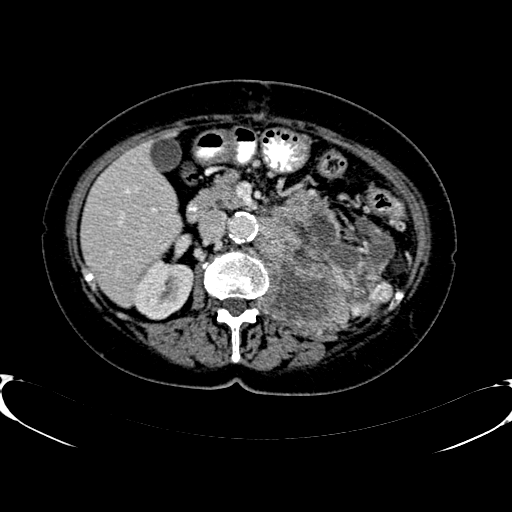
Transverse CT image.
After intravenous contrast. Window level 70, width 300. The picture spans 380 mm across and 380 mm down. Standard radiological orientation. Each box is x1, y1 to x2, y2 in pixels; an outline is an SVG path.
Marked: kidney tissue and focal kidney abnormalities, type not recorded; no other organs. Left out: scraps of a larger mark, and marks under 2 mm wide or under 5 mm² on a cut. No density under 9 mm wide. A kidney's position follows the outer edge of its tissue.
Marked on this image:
Right kidney tissue: outline M158 261H163L167 264L186 265L193 271V287L191 288L190 294L187 297L186 302L183 304L181 309L169 315L167 318L157 320L148 318L146 315L141 314L137 310L135 303V292L137 284L147 273L148 269Z, at the level of its upper pole. The left kidney is not seen on this cut.
No focal abnormality is recorded in the right kidney on this cut.